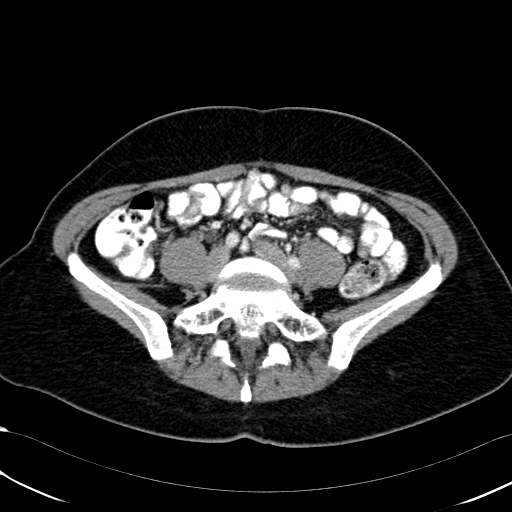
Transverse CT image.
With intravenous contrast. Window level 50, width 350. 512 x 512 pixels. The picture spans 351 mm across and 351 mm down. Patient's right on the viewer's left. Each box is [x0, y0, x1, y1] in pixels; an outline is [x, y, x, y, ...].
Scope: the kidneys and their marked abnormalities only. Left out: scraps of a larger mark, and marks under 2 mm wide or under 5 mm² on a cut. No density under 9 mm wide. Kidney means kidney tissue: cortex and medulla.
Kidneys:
The slice lies below the level of the kidneys, by about 5 cm; no kidney tissue is cut.